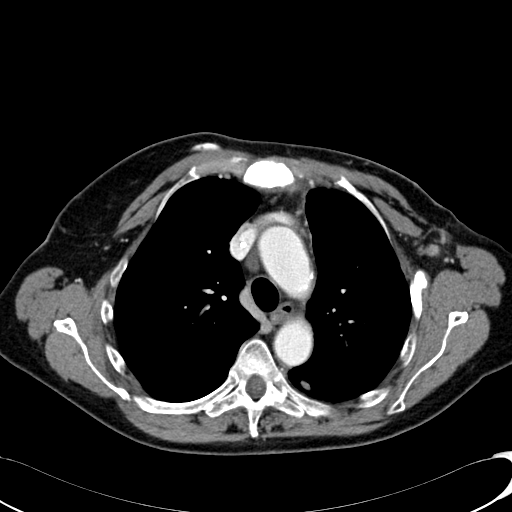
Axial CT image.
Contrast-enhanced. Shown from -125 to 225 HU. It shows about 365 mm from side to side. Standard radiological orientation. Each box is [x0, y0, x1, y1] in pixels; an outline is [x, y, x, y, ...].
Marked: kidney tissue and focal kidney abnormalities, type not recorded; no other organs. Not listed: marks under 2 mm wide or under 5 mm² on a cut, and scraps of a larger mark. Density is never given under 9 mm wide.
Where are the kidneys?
No kidney is on this slice, which lies about 16 cm above the level of the kidneys.
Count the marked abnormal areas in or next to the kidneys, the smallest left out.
None.